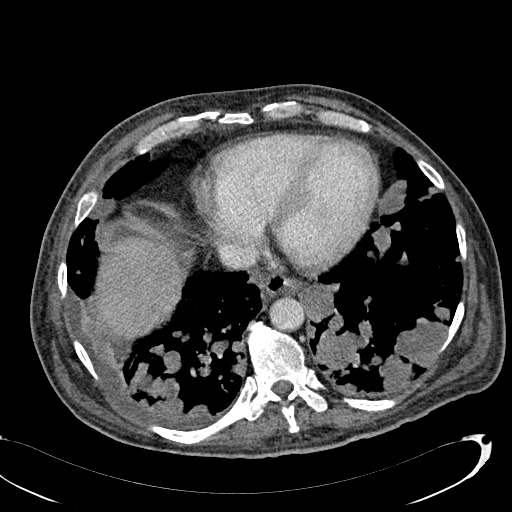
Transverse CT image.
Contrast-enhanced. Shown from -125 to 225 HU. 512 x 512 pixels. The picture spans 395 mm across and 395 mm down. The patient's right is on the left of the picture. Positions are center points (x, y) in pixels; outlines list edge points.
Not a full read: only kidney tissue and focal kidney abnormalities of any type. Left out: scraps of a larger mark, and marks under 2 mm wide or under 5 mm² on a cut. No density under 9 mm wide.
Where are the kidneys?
No kidney is on this slice, which lies roughly 6 cm above the level of the kidneys.
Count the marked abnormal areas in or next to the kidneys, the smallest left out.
None.